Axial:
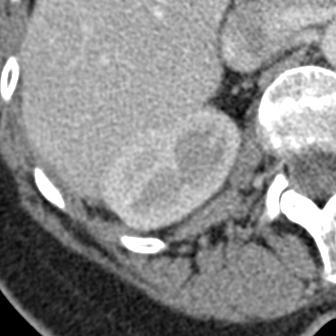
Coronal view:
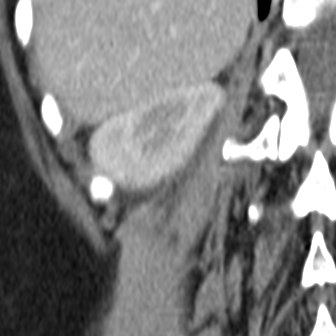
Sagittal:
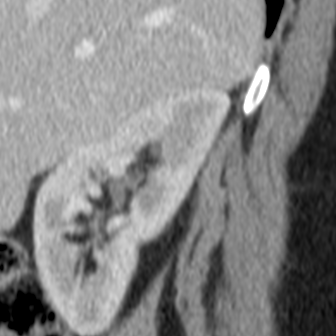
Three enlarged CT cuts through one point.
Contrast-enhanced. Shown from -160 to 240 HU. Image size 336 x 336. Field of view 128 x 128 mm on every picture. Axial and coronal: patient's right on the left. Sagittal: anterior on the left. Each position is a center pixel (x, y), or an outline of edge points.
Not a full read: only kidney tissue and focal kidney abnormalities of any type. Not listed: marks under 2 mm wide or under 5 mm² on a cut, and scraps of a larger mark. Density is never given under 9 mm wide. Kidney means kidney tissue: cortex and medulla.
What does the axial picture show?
Right kidney tissue: outline (203, 108) (217, 110) (228, 115) (238, 127) (240, 133) (240, 146) (235, 158) (235, 162) (228, 172) (226, 178) (220, 185) (218, 191) (209, 200) (202, 203) (191, 214) (179, 219) (176, 222) (173, 222) (169, 226) (158, 227) (155, 229) (155, 231) (142, 231) (140, 229) (128, 227) (121, 217) (104, 205) (104, 200) (102, 197) (102, 176) (104, 171) (113, 160) (121, 145) (134, 134) (146, 129) (151, 129) (153, 127) (165, 127) (172, 124) (177, 124) (194, 110) (201, 110), cut through its upper third.
The right kidney shows no marked focal lesion here.
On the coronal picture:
Right kidney tissue: outline (202, 81) (213, 81) (223, 89) (224, 103) (202, 137) (195, 151) (170, 179) (155, 184) (143, 191) (132, 191) (125, 190) (115, 185) (99, 170) (91, 155) (90, 141) (97, 128) (104, 121) (110, 120) (113, 117) (119, 116) (122, 113) (135, 108) (139, 101) (143, 101) (157, 93) (165, 93) (171, 89) (181, 89) (188, 85) (195, 85).
No focal abnormality is marked in the right kidney on this image.
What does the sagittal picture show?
Right kidney tissue: outline (195, 89) (224, 89) (229, 95) (230, 108) (215, 136) (215, 142) (208, 149) (187, 197) (167, 228) (156, 238) (145, 242) (138, 250) (136, 255) (138, 264) (133, 268) (132, 279) (125, 292) (119, 309) (107, 327) (95, 335) (77, 335) (67, 327) (51, 307) (41, 287) (39, 271) (36, 266) (34, 255) (34, 204) (42, 187) (43, 181) (56, 170) (59, 164) (68, 160) (76, 152) (89, 147) (93, 141) (105, 141) (110, 136) (119, 132) (122, 129) (124, 121) (127, 117) (146, 107) (153, 101) (160, 101) (166, 97) (174, 97) (180, 93) (188, 93).
No focal lesion is recorded in the right kidney on this cut.